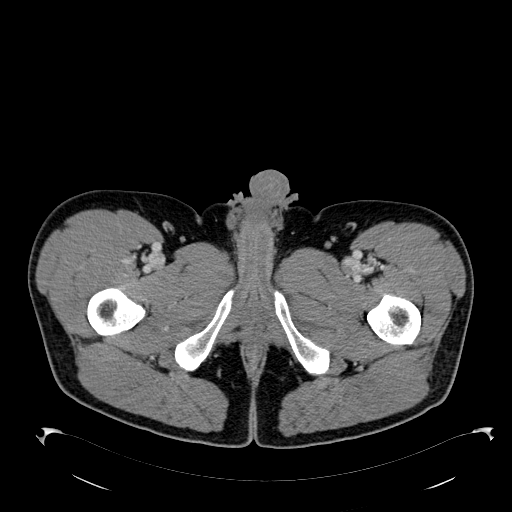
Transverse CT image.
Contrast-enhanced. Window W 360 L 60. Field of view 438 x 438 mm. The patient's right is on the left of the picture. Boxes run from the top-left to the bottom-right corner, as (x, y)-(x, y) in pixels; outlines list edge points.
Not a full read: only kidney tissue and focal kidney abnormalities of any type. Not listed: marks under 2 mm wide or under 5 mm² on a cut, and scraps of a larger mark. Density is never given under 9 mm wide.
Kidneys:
The slice lies below the level of the kidneys, by about 22 cm; no kidney tissue is cut.